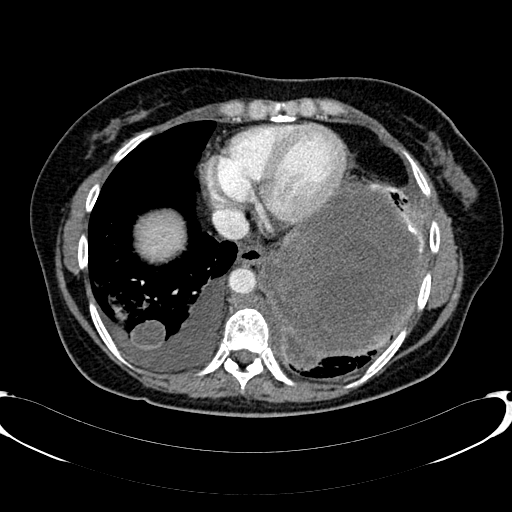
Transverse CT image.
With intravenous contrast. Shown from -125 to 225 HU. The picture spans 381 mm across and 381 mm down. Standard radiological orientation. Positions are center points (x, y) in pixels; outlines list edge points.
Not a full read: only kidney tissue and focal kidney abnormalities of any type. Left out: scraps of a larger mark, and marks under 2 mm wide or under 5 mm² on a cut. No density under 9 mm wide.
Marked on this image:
No kidney is on this slice, which lies about 5 cm above the level of the kidneys.